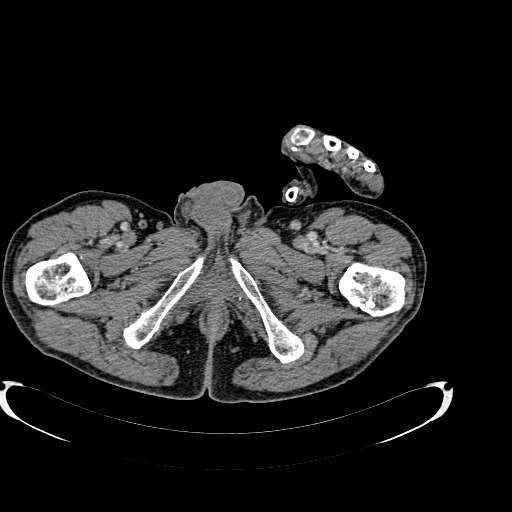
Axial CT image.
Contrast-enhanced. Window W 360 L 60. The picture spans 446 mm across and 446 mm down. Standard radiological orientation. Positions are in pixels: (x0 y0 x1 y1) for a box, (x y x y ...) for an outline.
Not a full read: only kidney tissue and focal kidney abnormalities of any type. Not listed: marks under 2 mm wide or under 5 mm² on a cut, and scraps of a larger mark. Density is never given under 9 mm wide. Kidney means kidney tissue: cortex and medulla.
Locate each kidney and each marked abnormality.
The slice lies below the level of the kidneys, by about 22 cm; no kidney tissue is cut.